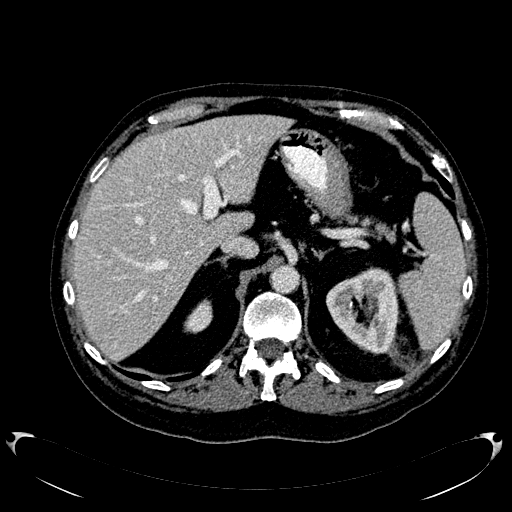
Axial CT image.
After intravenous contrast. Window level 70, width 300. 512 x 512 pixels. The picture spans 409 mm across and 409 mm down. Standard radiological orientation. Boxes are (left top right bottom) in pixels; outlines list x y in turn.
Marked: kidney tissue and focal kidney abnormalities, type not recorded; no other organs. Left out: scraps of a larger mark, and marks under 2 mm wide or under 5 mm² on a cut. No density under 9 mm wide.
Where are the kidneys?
The right renal parenchyma is at (183 300 215 334), at the level of its upper pole. Left kidney tissue: outline (371 270 384 271 390 277 395 290 397 302 397 320 395 325 394 337 392 340 396 344 413 345 413 362 395 350 394 350 391 353 391 355 388 355 381 352 368 351 354 343 344 334 343 331 335 323 329 308 327 307 327 296 335 287 342 284 339 282 343 282 353 277 360 276).
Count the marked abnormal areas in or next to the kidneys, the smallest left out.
One.
Lesion of the left kidney, at (389 349 412 371); only its edge is cut here.
The right kidney shows no marked lesion here.